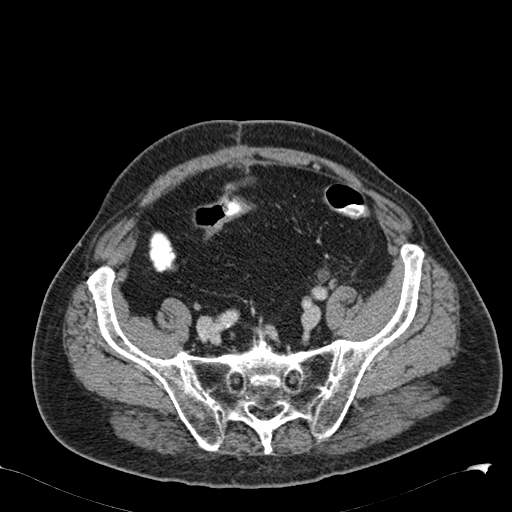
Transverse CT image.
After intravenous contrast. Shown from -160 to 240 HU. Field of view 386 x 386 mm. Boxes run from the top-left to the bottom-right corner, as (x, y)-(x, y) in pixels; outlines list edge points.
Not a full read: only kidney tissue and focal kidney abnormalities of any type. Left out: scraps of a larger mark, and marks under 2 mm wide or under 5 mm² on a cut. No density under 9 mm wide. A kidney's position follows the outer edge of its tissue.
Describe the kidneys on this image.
The slice lies below the level of the kidney, by roughly 6 cm; no kidney tissue is cut.